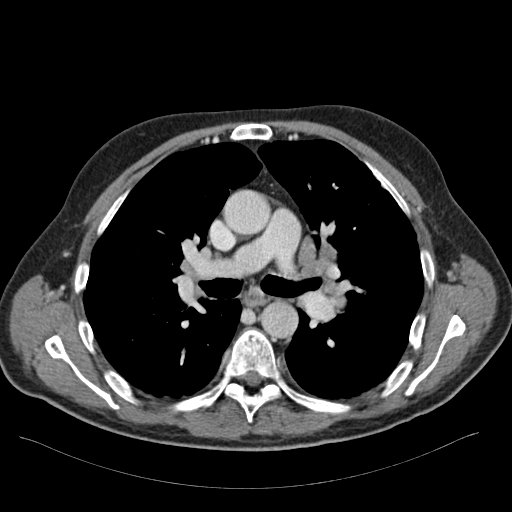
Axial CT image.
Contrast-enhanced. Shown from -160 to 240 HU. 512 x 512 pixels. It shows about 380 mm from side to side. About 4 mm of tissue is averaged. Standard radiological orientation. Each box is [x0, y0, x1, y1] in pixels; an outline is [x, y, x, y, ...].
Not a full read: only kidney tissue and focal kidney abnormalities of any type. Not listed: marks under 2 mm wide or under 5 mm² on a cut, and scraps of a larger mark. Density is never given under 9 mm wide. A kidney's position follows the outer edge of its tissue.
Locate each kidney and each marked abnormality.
This slice is about 16 cm above the level of the kidneys and shows no kidney.